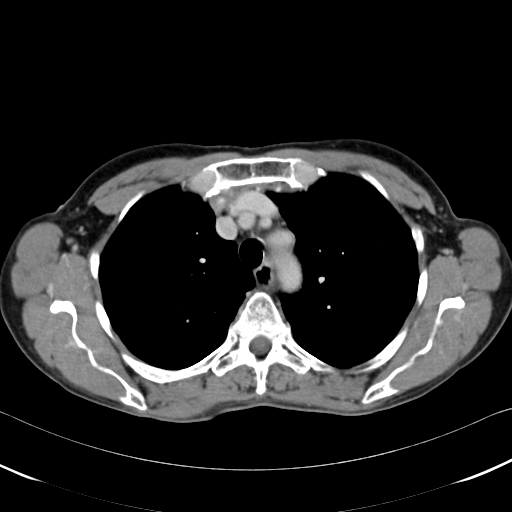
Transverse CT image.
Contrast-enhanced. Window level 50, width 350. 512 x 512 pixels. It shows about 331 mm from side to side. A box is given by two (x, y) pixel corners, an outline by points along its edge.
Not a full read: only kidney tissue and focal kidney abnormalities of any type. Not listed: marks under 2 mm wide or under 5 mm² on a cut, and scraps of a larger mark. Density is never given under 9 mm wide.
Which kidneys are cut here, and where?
No kidney is on this slice, which lies about 19 cm above the level of the kidneys.
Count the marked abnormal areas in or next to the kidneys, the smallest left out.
None.